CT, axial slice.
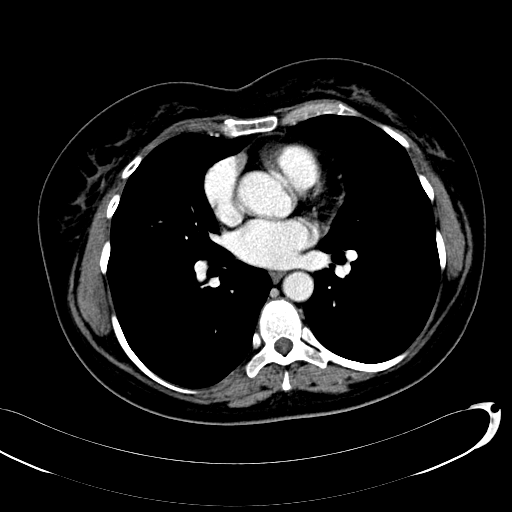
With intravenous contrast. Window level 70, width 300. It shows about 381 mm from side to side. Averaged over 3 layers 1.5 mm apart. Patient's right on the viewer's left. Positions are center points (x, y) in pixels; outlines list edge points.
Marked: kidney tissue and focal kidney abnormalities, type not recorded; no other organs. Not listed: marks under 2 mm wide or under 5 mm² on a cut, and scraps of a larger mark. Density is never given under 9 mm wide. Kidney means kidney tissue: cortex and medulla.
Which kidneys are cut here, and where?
This slice is roughly 13 cm above the level of the kidneys and shows no kidney.
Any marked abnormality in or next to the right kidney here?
No.
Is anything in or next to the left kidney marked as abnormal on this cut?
No.